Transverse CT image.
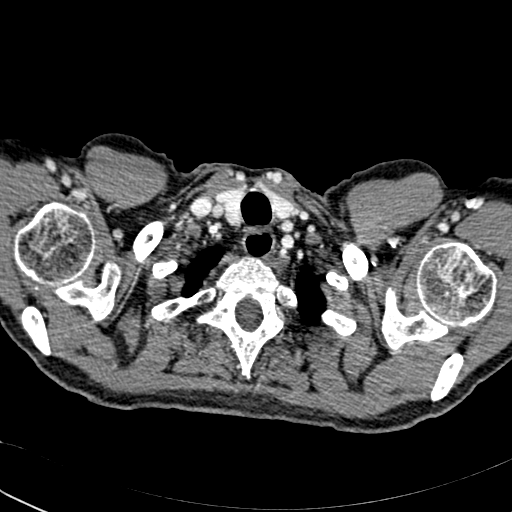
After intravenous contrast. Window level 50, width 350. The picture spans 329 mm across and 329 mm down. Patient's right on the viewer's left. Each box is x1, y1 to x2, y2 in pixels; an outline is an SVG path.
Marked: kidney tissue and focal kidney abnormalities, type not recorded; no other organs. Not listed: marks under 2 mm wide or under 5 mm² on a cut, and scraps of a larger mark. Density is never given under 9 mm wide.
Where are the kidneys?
This slice is roughly 27 cm above the level of the kidney and shows no kidney.
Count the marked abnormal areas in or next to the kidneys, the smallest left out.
None.